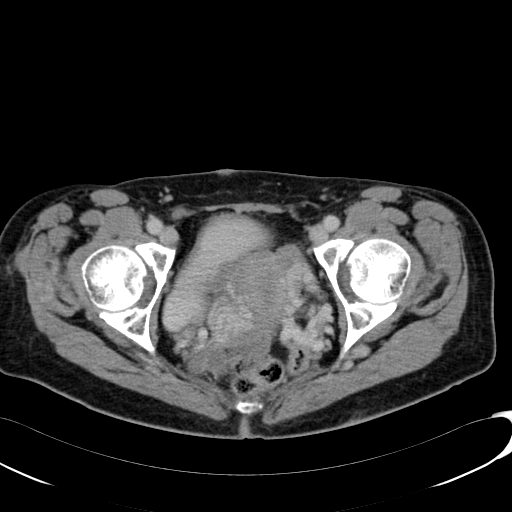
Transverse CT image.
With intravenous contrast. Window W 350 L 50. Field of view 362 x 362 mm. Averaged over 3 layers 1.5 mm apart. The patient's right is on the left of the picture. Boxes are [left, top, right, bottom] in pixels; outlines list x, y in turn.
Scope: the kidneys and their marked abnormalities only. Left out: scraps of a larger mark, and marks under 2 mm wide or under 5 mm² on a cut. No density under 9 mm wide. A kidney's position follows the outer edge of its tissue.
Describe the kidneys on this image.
No kidney is on this slice, which lies roughly 19 cm below the level of the kidneys.